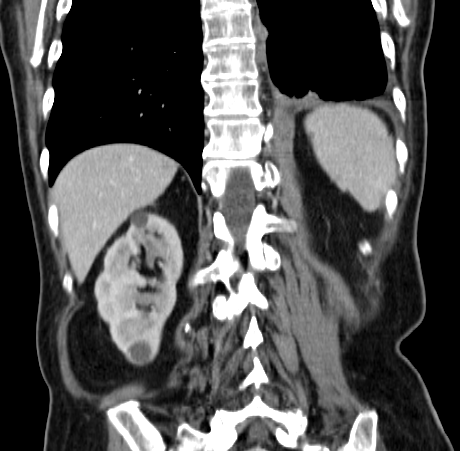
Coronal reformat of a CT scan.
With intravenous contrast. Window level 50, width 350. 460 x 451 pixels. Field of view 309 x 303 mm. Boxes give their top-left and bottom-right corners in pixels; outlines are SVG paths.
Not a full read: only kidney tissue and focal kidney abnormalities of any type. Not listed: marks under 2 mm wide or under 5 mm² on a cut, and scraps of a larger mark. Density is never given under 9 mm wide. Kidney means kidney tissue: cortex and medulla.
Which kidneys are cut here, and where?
Right kidney tissue: outline M148 212L165 217L174 225L181 243L183 261L180 276L175 285L176 300L162 328L161 341L154 358L150 361L149 349L143 343L138 342L129 350L133 357V360H130L113 341L111 330L100 315L95 294V285L102 271L108 249L129 228L130 224H134L139 229L145 227L148 218Z. The left kidney is not seen on this cut.
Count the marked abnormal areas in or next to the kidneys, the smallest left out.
Two.
- The right kidney has a lesion of 15 by 14 mm, lower pole, at x1=128 y1=341 x2=151 y2=365; mean about 20 HU, darker than the nearby kidney tissue (about 120 HU).
- The right kidney has a lesion of 13 by 11 mm, upper pole, at x1=130 y1=210 x2=149 y2=230; about 15 HU inside, near water density.